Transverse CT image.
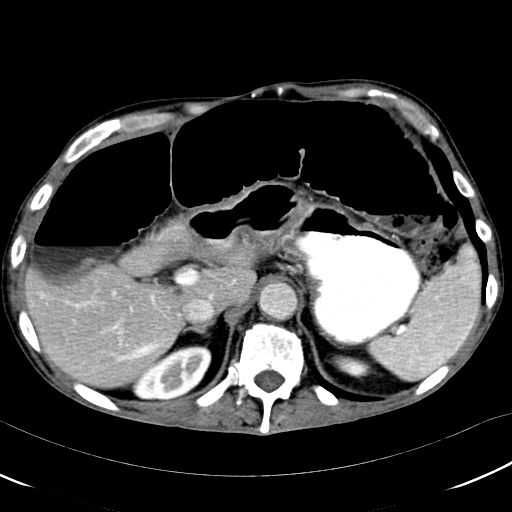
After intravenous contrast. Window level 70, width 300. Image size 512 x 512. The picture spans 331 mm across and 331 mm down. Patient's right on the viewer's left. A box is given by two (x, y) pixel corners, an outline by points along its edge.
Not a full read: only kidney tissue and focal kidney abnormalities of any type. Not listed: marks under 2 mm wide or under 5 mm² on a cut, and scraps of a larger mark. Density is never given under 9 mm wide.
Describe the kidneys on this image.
Right kidney tissue: outline (185, 349) (205, 349) (210, 353) (209, 366) (204, 372) (203, 378) (195, 387) (185, 394) (174, 396) (172, 399) (143, 398) (136, 393) (137, 382) (142, 376) (166, 357), at the level of its upper third. Left kidney tissue: outline (344, 359) (358, 361) (363, 365) (364, 372) (359, 376) (348, 374) (343, 370) (340, 364) (340, 361); the slice crosses its upper third.
No focal abnormality is marked in either kidney on this image.